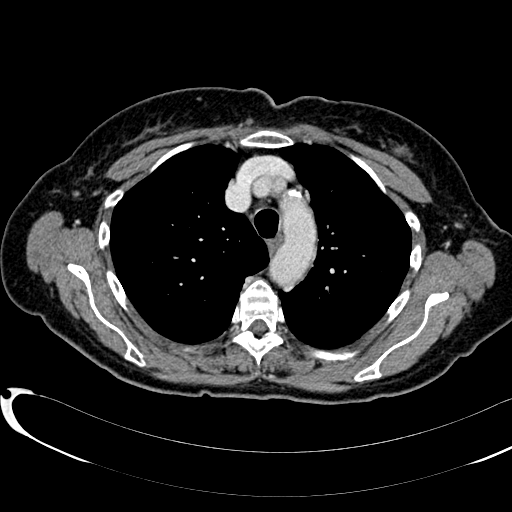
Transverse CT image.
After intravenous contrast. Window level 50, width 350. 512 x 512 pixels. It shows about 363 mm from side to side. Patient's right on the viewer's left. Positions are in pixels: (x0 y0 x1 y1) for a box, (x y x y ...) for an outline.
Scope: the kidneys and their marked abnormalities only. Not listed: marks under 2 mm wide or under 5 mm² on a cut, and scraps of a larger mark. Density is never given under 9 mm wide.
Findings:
This slice is roughly 19 cm above the level of the kidneys and shows no kidney.